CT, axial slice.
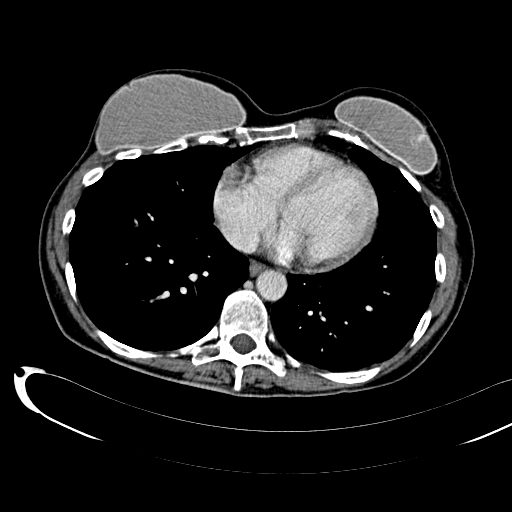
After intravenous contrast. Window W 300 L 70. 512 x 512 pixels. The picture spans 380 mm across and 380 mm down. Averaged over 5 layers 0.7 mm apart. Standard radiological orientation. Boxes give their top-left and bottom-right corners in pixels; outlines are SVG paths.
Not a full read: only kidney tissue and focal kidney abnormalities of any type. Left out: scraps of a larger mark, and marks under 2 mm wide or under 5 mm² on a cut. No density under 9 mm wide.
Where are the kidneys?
No kidney is on this slice, which lies roughly 6 cm above the level of the kidneys.
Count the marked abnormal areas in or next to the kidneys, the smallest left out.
None.